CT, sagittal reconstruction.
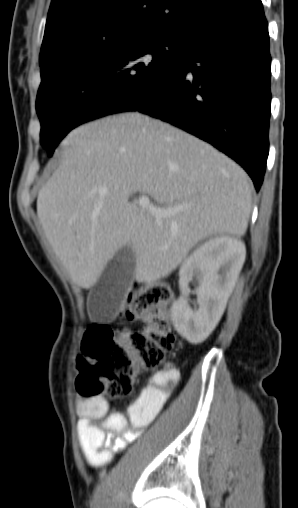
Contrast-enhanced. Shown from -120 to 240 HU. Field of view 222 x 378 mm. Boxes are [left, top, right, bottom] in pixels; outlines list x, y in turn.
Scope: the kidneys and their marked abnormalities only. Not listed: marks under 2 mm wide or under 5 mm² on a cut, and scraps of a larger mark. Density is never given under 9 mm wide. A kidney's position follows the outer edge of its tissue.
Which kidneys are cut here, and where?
Right kidney tissue: [169, 234, 248, 347].
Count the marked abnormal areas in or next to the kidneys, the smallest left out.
None.
The right kidney shows no marked focal abnormality here.